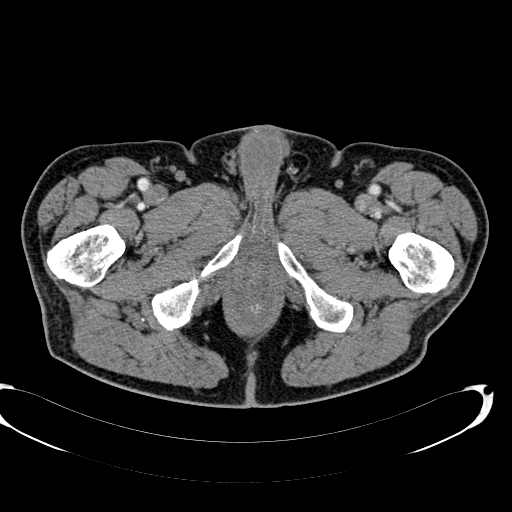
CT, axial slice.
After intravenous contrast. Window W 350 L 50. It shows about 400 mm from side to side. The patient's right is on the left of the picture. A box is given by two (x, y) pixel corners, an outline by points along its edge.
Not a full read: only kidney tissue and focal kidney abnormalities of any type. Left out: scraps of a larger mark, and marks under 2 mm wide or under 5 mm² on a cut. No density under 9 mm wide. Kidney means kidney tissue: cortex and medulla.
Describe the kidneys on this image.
This slice is about 22 cm below the level of the kidney and shows no kidney.